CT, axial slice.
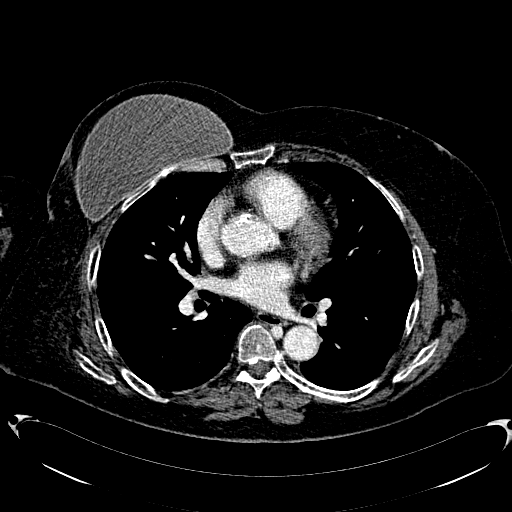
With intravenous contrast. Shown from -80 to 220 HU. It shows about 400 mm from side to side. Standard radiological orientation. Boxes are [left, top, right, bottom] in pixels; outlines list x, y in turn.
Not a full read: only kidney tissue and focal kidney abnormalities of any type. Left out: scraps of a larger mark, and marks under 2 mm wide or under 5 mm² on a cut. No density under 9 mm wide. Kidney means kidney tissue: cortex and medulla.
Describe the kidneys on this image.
No kidney is on this slice, which lies about 13 cm above the level of the kidneys.